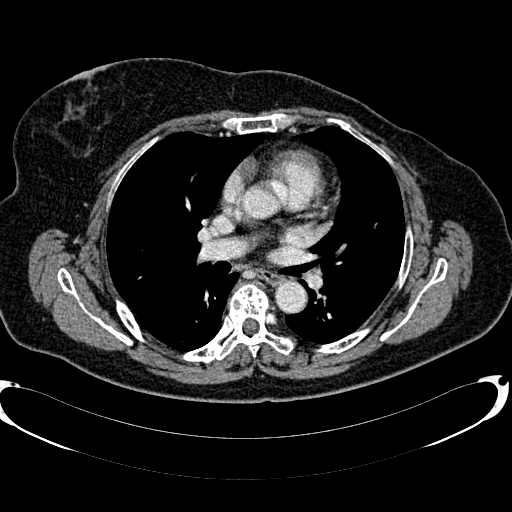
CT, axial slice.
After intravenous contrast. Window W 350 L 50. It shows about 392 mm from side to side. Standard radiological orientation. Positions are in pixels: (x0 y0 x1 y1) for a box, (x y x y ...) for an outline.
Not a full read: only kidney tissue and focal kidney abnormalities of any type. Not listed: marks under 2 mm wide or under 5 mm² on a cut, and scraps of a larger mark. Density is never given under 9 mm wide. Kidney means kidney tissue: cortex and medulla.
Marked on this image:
The slice lies above the level of the kidneys, by roughly 13 cm; no kidney tissue is cut.